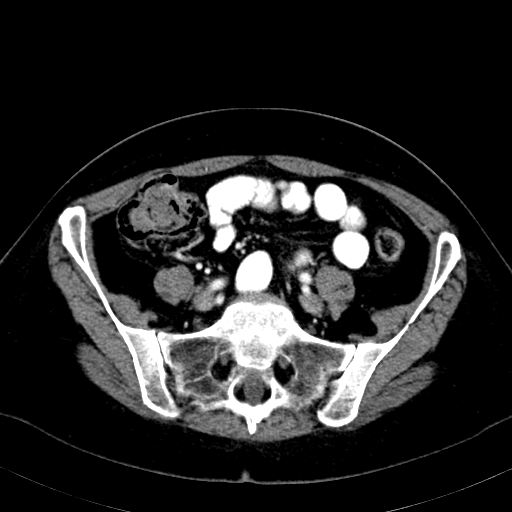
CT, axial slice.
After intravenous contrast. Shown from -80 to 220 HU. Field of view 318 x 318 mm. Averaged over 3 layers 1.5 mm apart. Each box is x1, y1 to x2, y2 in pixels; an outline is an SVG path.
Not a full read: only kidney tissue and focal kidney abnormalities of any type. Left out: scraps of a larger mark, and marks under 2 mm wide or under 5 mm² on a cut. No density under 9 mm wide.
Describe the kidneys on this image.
This slice is about 9 cm below the level of the kidneys and shows no kidney.